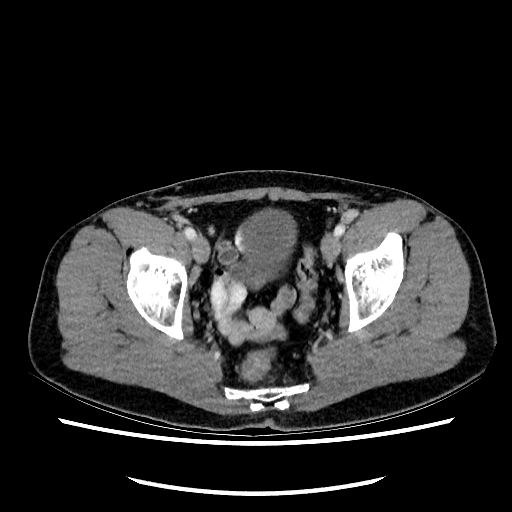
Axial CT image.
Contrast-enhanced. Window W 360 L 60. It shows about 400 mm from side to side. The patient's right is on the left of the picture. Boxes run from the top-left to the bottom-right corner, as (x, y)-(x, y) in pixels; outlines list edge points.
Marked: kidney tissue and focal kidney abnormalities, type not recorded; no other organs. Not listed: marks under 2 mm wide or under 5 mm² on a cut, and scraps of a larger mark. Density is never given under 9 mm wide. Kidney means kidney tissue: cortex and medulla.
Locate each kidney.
No kidney is on this slice, which lies roughly 15 cm below the level of the kidneys.
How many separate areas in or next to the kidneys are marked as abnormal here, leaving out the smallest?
None.